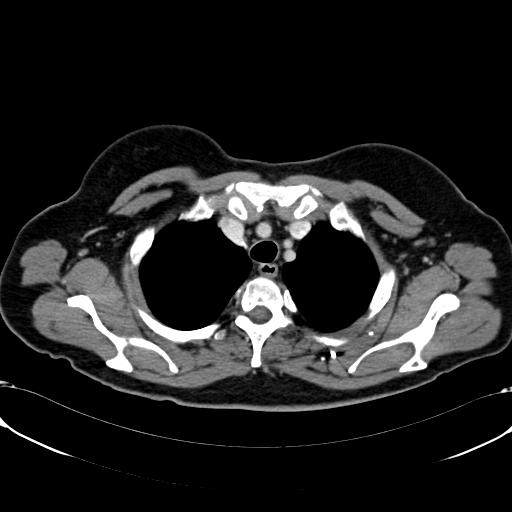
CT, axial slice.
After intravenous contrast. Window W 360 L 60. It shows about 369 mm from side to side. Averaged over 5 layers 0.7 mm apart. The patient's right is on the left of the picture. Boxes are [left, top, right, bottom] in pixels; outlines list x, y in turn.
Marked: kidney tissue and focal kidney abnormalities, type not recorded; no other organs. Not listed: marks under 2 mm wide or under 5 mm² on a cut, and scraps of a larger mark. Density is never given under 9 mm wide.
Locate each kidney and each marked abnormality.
No kidney is on this slice, which lies roughly 21 cm above the level of the kidneys.